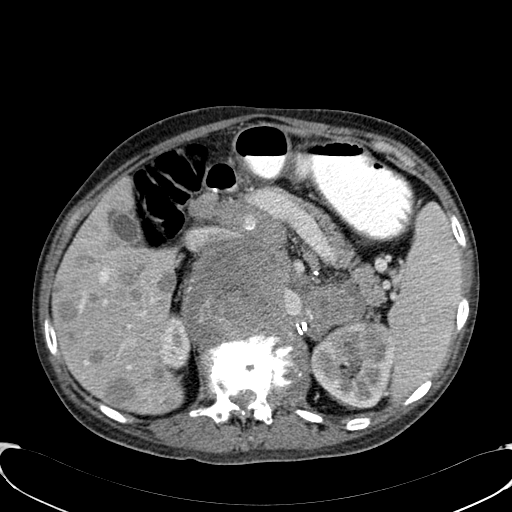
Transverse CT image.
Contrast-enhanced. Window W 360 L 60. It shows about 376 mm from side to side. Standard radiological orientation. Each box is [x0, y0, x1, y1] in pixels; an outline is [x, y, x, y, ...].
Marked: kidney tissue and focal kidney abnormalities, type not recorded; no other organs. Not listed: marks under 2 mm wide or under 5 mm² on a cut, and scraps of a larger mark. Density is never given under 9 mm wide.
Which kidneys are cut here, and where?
The right renal parenchyma is at [159, 316, 191, 369]; the slice crosses its upper third. Left kidney [310, 323, 395, 410], cut through its upper third.
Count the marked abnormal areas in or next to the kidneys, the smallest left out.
None to list on this cut.
The right kidney shows no marked focal abnormality here.